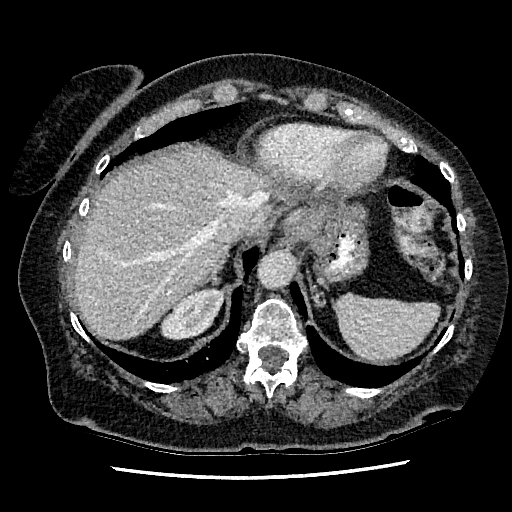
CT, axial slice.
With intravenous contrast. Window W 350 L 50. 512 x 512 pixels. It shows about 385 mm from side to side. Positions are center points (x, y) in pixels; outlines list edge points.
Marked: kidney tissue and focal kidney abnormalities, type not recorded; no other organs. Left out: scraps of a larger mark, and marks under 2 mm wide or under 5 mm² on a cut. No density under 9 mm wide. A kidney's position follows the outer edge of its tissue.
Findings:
Right kidney tissue: outline (203, 289) (215, 289) (221, 292) (223, 295) (222, 305) (213, 324) (206, 331) (193, 338) (166, 338) (161, 333) (161, 326) (166, 316) (172, 313) (174, 307) (181, 300); the slice crosses its upper pole. The left kidney is not seen on this cut.
The right kidney shows no marked focal lesion here.